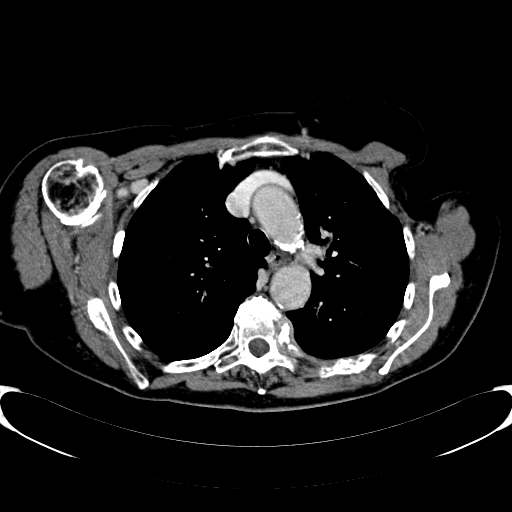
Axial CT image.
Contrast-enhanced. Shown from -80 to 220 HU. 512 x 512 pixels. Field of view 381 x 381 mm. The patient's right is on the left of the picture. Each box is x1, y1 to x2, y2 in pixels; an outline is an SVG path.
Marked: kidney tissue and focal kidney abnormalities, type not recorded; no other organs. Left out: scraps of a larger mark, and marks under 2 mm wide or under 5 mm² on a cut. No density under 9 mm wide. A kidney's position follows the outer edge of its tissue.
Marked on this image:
This slice is about 14 cm above the level of the kidneys and shows no kidney.